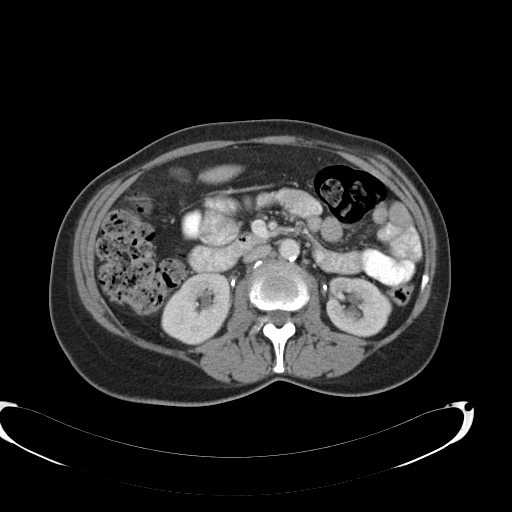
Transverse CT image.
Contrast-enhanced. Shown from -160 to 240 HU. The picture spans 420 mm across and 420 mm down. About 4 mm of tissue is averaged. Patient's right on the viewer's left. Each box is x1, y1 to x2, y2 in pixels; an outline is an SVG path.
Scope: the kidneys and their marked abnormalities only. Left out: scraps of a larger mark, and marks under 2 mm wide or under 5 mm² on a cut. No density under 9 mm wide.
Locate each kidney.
Right kidney tissue: x1=160 y1=271 x2=231 y2=346. The left renal parenchyma is at x1=325 y1=276 x2=393 y2=338.
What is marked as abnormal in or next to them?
No focal lesion is recorded in either kidney on this cut.